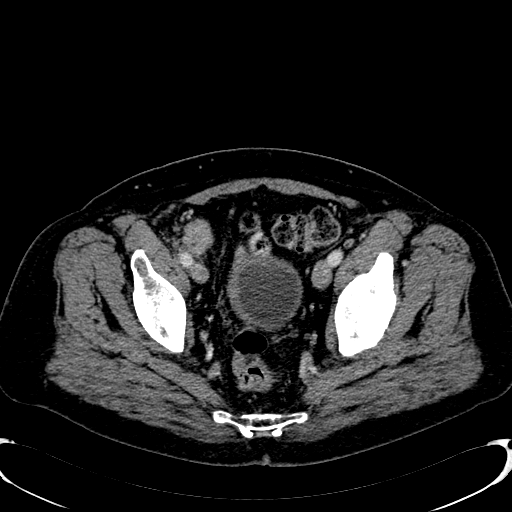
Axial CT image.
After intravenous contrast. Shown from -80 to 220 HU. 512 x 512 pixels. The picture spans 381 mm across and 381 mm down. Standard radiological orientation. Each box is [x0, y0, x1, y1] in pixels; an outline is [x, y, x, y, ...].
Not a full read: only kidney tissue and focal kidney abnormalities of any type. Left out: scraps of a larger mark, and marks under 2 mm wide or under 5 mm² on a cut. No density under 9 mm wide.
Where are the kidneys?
The slice lies below the level of the kidneys, by about 14 cm; no kidney tissue is cut.
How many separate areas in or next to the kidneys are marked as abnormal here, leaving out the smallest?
None.